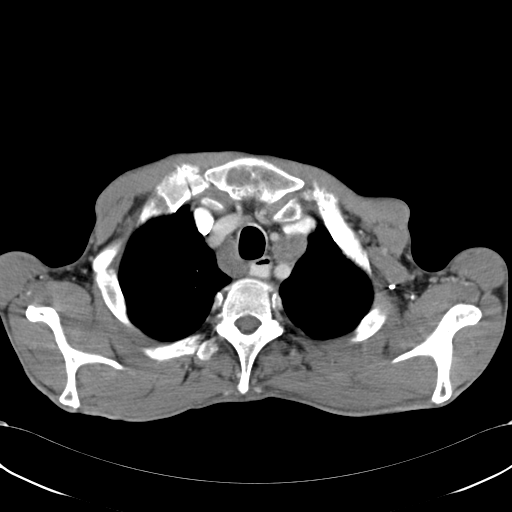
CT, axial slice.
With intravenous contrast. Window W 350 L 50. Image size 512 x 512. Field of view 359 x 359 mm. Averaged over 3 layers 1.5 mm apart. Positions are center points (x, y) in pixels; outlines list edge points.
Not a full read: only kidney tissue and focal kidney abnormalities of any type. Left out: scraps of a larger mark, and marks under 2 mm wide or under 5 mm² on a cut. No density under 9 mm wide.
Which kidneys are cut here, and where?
This slice is about 28 cm above the level of the kidney and shows no kidney.
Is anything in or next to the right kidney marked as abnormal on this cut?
No.
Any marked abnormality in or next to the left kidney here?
No.